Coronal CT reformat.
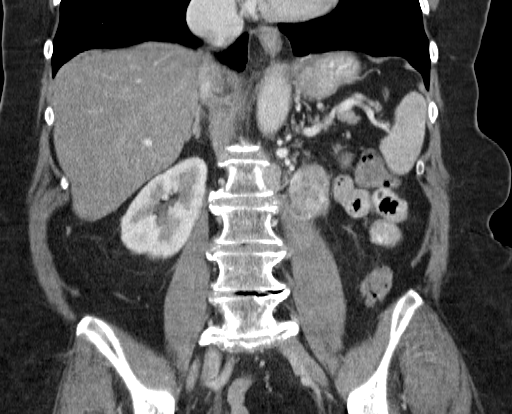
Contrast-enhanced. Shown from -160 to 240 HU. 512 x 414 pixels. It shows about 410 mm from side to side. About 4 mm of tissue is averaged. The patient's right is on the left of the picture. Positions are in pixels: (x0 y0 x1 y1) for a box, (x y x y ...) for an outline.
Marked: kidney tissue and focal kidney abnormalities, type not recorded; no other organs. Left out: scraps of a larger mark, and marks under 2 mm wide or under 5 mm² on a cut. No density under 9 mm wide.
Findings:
Right kidney (121 155 208 256). The left kidney is not seen on this cut.
The right kidney shows no marked focal lesion here.